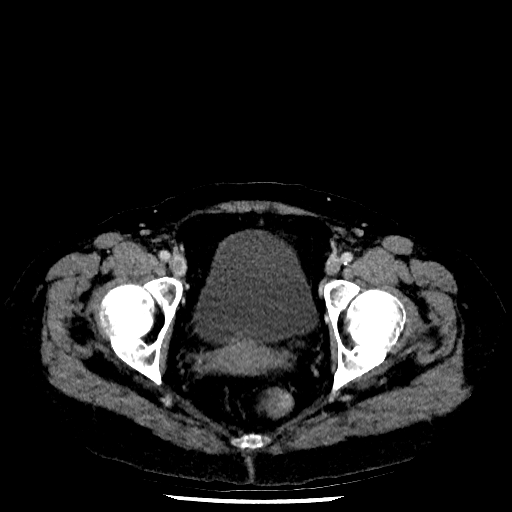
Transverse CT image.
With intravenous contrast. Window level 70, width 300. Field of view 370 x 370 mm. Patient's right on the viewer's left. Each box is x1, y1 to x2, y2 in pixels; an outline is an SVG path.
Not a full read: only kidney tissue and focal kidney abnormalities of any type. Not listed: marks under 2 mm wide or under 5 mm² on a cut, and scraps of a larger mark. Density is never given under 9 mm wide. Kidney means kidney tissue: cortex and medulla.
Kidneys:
This slice is roughly 13 cm below the level of the kidneys and shows no kidney.